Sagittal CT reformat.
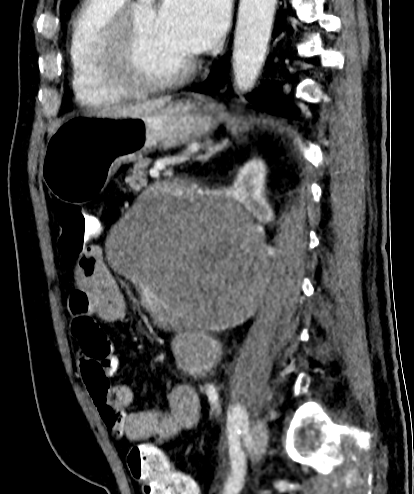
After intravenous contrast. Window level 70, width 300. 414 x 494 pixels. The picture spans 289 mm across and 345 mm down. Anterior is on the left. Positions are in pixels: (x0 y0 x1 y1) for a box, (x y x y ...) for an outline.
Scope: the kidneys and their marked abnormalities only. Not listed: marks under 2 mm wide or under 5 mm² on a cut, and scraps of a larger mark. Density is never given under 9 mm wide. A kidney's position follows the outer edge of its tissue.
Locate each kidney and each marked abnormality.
Left kidney tissue: outline (254 158 261 159 266 166 265 192 266 196 275 208 274 218 269 227 265 227 264 223 260 222 257 218 253 217 251 215 251 211 247 207 232 198 228 198 214 190 229 187 233 183 240 169 246 163).
[{"finding": "lesion", "kidney": "left", "size": "140 by 115 mm", "density": "attenuation near 60 HU, lower than the kidney tissue beside it (about 85 HU)", "location": "outline (174 179 189 179 202 189 211 190 223 194 242 203 245 207 251 208 252 215 258 218 261 222 265 223 264 226 266 228 266 235 268 238 267 242 271 247 270 258 272 261 272 275 268 289 267 299 264 305 242 325 229 331 215 333 212 335 214 340 218 343 224 353 215 371 206 377 191 376 179 367 174 346 175 333 166 328 162 328 152 322 146 315 142 298 139 293 127 279 118 275 107 265 107 239 113 228 130 212 142 191 157 183 166 182)"}]